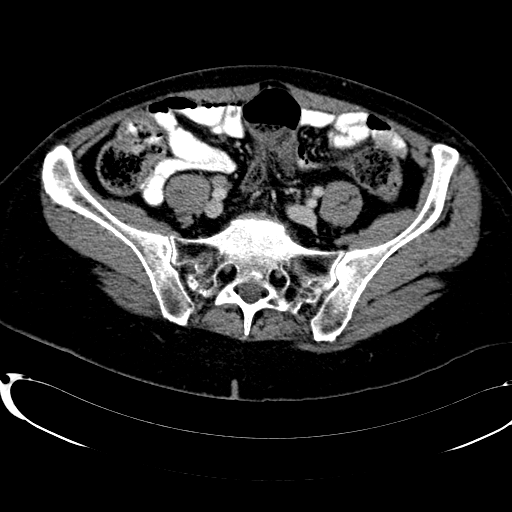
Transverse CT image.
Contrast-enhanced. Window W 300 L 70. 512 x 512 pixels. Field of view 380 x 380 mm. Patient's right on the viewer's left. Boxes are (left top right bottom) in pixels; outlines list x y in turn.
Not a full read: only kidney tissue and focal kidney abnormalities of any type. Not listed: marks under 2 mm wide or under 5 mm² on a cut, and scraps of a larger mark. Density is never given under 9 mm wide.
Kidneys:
No kidney is on this slice, which lies roughly 3 cm below the level of the kidneys.